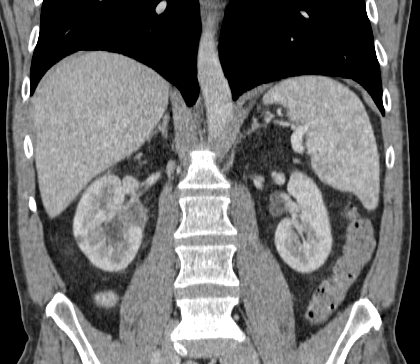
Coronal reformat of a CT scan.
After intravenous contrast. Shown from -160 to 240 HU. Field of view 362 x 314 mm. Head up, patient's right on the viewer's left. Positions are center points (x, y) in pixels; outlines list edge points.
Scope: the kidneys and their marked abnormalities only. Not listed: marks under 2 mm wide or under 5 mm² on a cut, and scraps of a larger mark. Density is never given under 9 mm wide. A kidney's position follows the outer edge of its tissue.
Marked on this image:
Right kidney tissue: outline (107, 174) (112, 176) (118, 176) (120, 178) (122, 190) (124, 192) (123, 204) (127, 208) (126, 211) (122, 212) (126, 212) (126, 216) (132, 216) (134, 214) (142, 212) (143, 212) (140, 208) (143, 206) (147, 211) (142, 243) (139, 247) (135, 259) (122, 272) (104, 272) (94, 266) (92, 263) (90, 263) (86, 255) (82, 252) (78, 244) (78, 241) (75, 238) (75, 214) (78, 210) (78, 205) (82, 195) (94, 181) (101, 176) (105, 176). Left kidney tissue: outline (293, 172) (300, 172) (304, 176) (308, 176) (317, 186) (320, 194) (322, 195) (328, 218) (328, 223) (331, 228) (331, 252) (327, 257) (325, 263) (318, 270) (314, 270) (311, 273) (301, 273) (289, 266) (280, 256) (275, 244) (276, 228) (282, 219) (294, 219) (299, 215) (298, 203) (295, 198) (289, 193) (288, 190) (289, 179).
Abnormality of the right kidney, medial part, 18 x 16 mm, at center (132, 208); average density 30 HU, darker than the nearby kidney tissue (about 65 HU).
No focal abnormality is marked in the left kidney on this image.